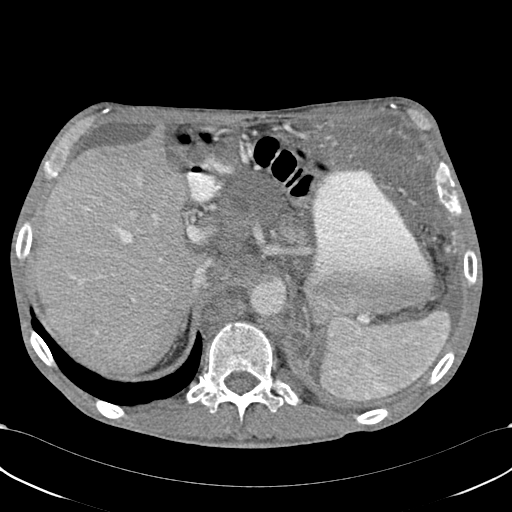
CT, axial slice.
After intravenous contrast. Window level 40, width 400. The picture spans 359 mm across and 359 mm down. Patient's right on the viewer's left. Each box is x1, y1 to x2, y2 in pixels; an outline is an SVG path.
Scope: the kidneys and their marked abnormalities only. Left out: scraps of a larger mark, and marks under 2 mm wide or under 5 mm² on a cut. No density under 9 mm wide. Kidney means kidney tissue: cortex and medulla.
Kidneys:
No kidney is on this slice, which lies less than 3 cm above the level of the kidney.